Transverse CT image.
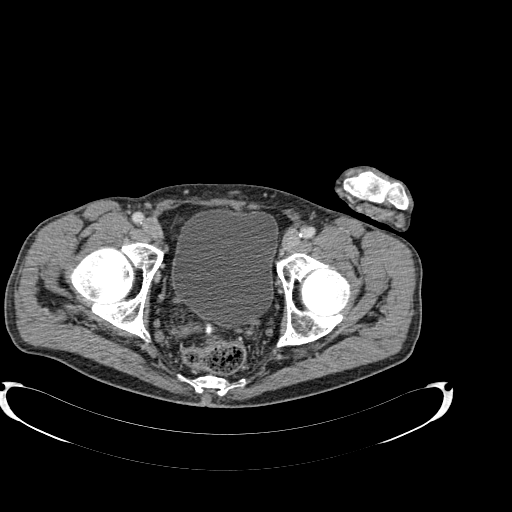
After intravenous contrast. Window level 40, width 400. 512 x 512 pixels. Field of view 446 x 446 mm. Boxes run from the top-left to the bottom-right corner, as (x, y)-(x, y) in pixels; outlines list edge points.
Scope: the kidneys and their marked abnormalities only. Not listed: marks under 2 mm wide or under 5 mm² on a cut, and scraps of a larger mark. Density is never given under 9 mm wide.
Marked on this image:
No kidney is on this slice, which lies about 15 cm below the level of the kidneys.